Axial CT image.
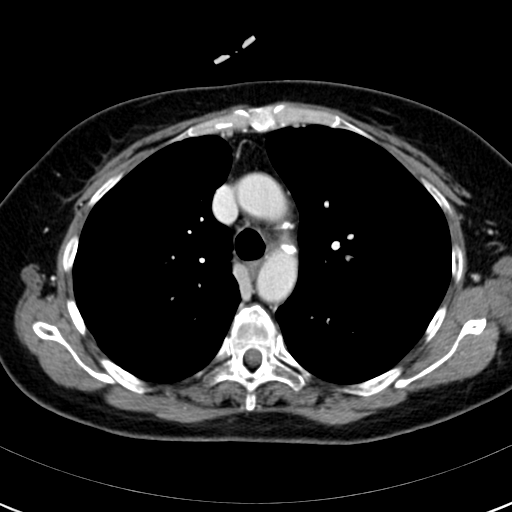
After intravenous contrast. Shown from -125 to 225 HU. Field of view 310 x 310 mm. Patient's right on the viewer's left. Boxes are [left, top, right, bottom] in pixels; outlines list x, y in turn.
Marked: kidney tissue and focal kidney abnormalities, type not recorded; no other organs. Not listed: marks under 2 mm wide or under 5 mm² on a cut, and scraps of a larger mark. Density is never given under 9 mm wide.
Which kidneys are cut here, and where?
This slice is roughly 16 cm above the level of the kidneys and shows no kidney.
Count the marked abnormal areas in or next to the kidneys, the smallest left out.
None.